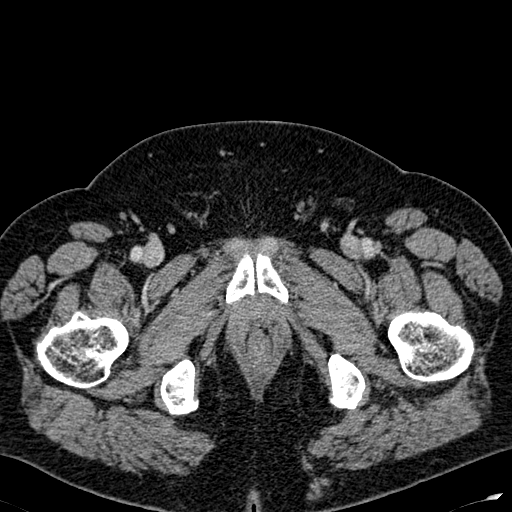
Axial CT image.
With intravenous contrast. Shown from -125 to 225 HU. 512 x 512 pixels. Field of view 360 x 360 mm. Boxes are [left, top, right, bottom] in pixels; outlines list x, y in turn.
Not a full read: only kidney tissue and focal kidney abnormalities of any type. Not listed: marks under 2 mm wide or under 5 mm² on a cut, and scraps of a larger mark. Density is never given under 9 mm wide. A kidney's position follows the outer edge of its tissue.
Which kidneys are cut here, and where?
No kidney is on this slice, which lies roughly 23 cm below the level of the kidneys.
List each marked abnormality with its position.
None.